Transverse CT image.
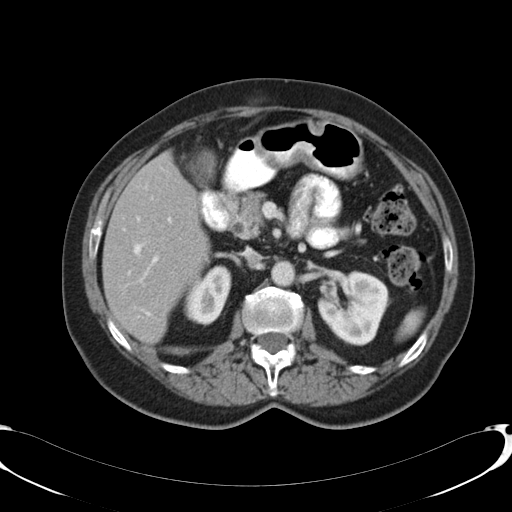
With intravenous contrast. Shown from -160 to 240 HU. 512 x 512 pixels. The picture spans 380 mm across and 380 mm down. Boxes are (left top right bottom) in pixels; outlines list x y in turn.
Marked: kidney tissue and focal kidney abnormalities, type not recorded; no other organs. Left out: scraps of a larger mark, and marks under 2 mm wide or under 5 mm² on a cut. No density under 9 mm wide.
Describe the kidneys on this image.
Right kidney (183 265 232 327), at the level of its upper pole. Left kidney (316 269 390 347), at the level of its interpolar region.
No focal abnormality is marked in either kidney on this image.